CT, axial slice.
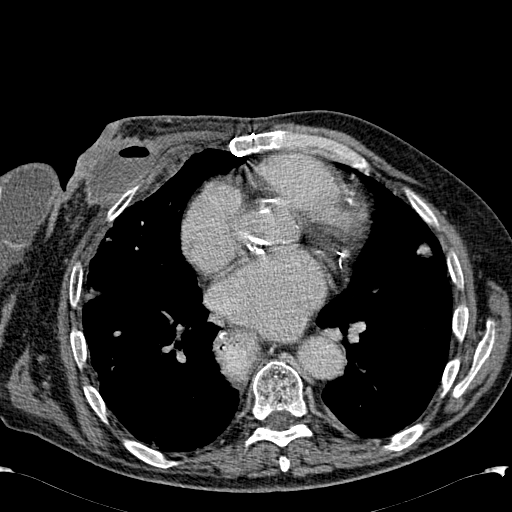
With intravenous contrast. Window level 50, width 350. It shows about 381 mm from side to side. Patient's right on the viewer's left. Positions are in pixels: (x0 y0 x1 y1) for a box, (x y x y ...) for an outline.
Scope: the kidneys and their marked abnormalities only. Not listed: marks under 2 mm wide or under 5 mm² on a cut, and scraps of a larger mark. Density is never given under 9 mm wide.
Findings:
No kidney is on this slice, which lies roughly 11 cm above the level of the kidneys.